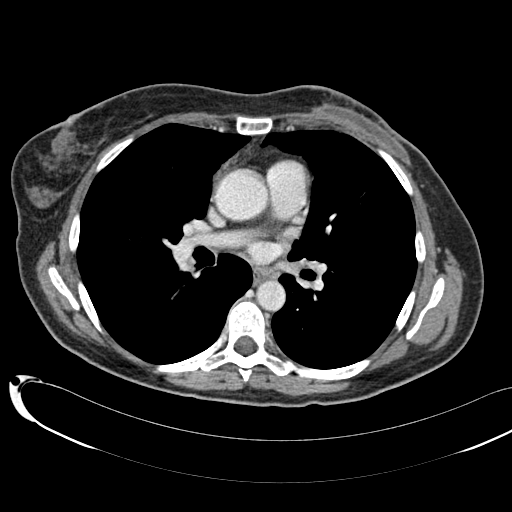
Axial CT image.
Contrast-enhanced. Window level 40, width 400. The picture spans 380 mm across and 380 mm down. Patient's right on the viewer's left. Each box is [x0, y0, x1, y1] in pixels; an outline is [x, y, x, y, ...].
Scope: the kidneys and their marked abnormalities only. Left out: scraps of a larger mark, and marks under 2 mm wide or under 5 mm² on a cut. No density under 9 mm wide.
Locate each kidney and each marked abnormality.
No kidney is on this slice, which lies about 12 cm above the level of the kidneys.